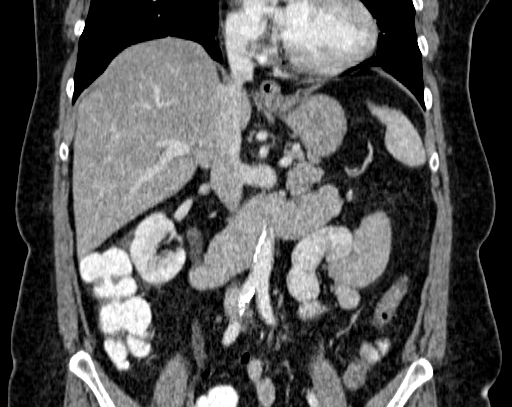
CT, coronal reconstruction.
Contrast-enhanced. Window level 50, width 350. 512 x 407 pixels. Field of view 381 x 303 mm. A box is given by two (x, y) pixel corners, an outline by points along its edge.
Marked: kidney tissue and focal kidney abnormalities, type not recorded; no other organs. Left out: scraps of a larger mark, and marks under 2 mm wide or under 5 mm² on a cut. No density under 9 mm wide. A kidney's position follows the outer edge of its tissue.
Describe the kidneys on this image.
Right kidney tissue: outline (154, 213) (165, 214) (173, 225) (173, 232) (167, 234) (159, 244) (156, 251) (156, 254) (162, 261) (168, 255) (169, 252) (177, 248) (183, 248) (186, 252) (186, 260) (177, 275) (160, 286) (151, 286) (139, 276) (139, 272) (130, 254) (130, 244) (133, 240) (134, 230) (137, 228) (140, 222). No left kidney on this image.
The right kidney shows no marked focal abnormality here.